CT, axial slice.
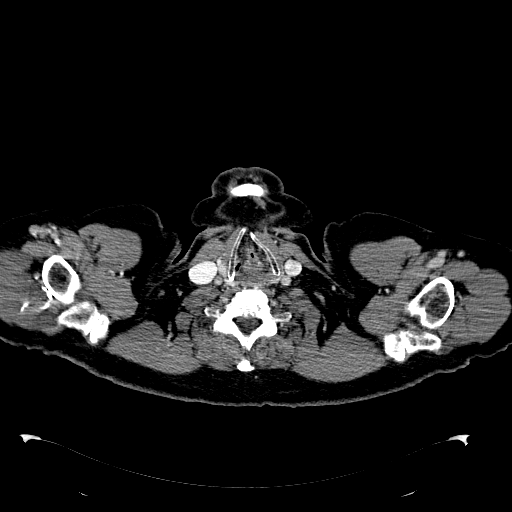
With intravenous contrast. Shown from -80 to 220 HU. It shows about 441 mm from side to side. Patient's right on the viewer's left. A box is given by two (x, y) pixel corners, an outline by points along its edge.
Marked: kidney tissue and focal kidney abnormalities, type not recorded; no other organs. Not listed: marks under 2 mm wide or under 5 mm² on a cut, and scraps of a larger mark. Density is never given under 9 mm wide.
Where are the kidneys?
This slice is roughly 27 cm above the level of the kidneys and shows no kidney.
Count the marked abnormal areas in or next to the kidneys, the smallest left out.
None.